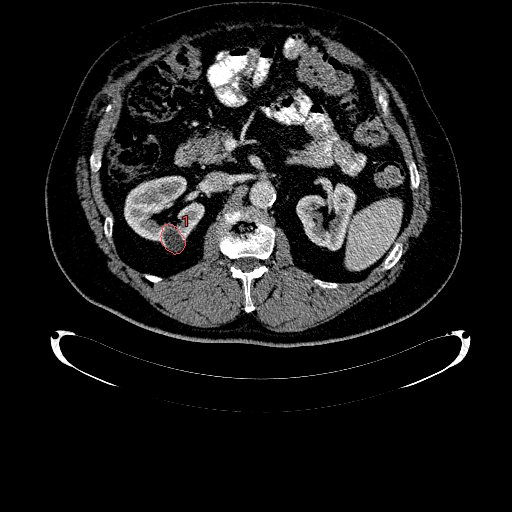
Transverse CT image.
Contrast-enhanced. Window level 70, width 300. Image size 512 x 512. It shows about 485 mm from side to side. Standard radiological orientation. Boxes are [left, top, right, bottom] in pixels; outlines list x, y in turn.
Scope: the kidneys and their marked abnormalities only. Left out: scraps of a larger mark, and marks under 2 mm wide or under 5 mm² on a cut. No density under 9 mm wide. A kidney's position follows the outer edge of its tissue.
Right kidney tissue: in two parts, outline [171, 176, 183, 177, 186, 181, 186, 190, 181, 195, 173, 199, 166, 205, 157, 208, 152, 216, 155, 224, 158, 227, 164, 227, 162, 236, 165, 245, 164, 246, 160, 243, 147, 239, 136, 232, 129, 225, 125, 217, 124, 208, 127, 201, 127, 197, 133, 189, 149, 181] and outline [193, 203, 197, 203, 204, 207, 204, 215, 201, 221, 195, 226, 188, 235, 187, 239, 184, 240, 178, 233, 175, 226, 181, 220, 179, 217, 179, 213, 187, 206]. Left kidney tissue: outline [338, 184, 345, 185, 353, 190, 356, 195, 356, 203, 352, 214, 345, 221, 346, 232, 342, 246, 338, 250, 330, 250, 310, 241, 305, 233, 300, 218, 296, 212, 296, 207, 301, 198, 306, 195, 319, 195, 324, 198, 327, 205, 321, 207, 318, 210, 322, 214, 321, 226, 324, 229, 328, 229, 330, 222, 333, 221, 337, 216, 333, 210, 332, 198, 335, 188], cut through its upper third.
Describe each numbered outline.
1. Focal abnormality of the right kidney, posterior part, 28 by 18 mm, about 10 HU inside, darker than the nearby kidney tissue (about 110 HU).